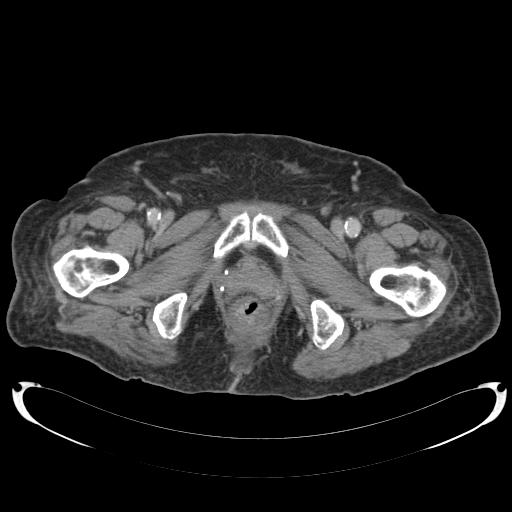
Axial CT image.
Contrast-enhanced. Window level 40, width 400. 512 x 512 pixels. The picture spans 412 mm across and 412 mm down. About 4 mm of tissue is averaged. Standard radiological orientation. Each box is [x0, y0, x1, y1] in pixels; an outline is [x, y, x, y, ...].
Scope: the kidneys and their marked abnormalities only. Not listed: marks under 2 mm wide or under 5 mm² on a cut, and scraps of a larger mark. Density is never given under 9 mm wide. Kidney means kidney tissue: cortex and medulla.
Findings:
The slice lies below the level of the kidneys, by about 19 cm; no kidney tissue is cut.